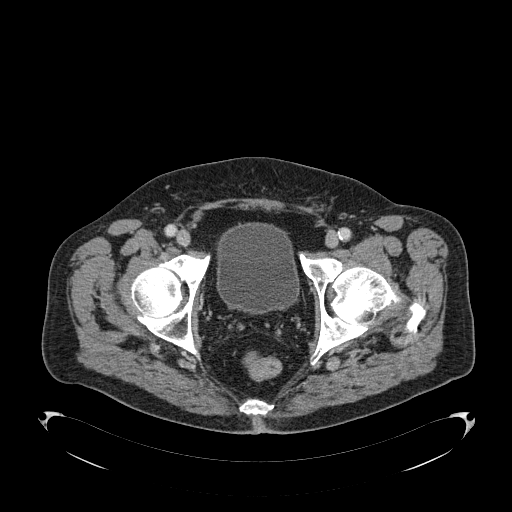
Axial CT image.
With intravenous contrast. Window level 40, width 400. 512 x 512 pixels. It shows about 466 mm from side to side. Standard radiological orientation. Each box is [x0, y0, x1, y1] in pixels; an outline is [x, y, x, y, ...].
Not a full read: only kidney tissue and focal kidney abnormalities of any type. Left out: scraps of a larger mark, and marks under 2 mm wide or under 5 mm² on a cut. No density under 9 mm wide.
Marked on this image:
No kidney is on this slice, which lies roughly 20 cm below the level of the kidneys.